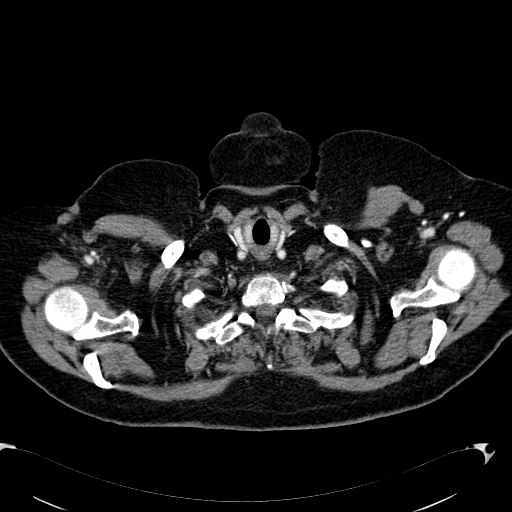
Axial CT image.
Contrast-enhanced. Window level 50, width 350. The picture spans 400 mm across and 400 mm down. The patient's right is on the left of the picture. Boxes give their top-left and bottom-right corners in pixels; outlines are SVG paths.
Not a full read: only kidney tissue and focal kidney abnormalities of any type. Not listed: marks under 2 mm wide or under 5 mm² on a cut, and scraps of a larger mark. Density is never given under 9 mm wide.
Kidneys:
The slice lies above the level of the kidneys, by about 24 cm; no kidney tissue is cut.